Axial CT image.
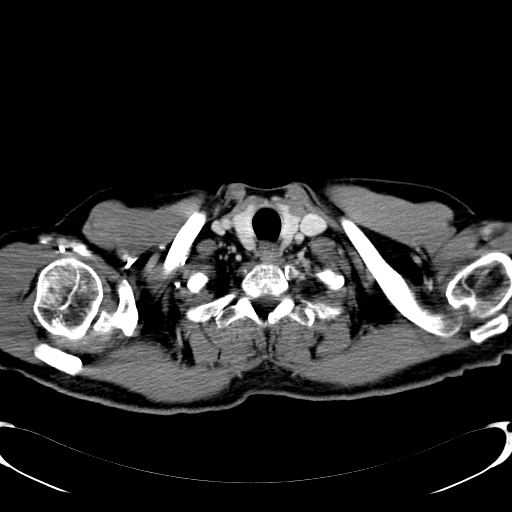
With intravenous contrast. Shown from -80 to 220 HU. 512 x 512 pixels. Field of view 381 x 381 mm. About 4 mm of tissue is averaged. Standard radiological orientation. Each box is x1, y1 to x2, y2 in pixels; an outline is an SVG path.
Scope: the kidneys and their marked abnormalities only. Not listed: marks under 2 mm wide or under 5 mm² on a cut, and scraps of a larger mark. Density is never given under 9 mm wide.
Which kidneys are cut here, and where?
This slice is about 28 cm above the level of the kidneys and shows no kidney.
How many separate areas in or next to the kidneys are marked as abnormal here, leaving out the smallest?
None.